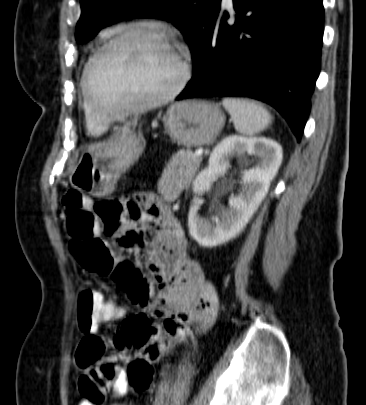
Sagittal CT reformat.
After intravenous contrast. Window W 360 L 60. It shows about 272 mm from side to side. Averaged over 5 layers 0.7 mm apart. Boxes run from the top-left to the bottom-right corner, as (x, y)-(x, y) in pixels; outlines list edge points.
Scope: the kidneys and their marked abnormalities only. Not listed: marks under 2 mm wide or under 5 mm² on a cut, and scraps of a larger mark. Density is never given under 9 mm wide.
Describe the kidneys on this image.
Left kidney (185, 133)-(285, 249).
8 x 6 mm lesion of the left kidney, posterior upper pole, at (253, 140)-(266, 150).